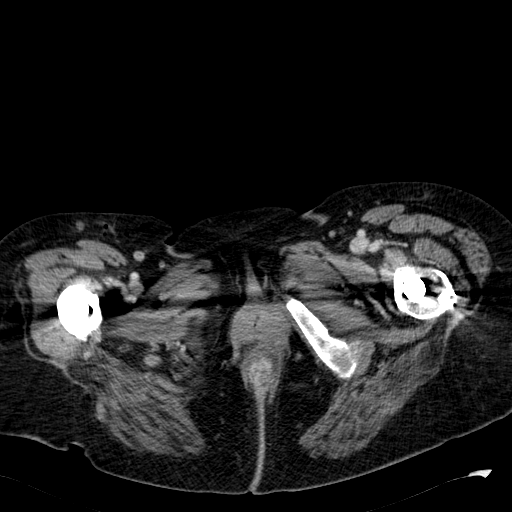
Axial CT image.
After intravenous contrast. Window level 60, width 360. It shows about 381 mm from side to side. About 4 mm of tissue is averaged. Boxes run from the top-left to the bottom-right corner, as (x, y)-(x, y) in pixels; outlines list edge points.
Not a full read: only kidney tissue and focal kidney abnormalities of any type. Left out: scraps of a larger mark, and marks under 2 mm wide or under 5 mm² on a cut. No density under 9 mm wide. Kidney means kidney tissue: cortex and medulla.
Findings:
The slice lies below the level of the kidneys, by about 20 cm; no kidney tissue is cut.